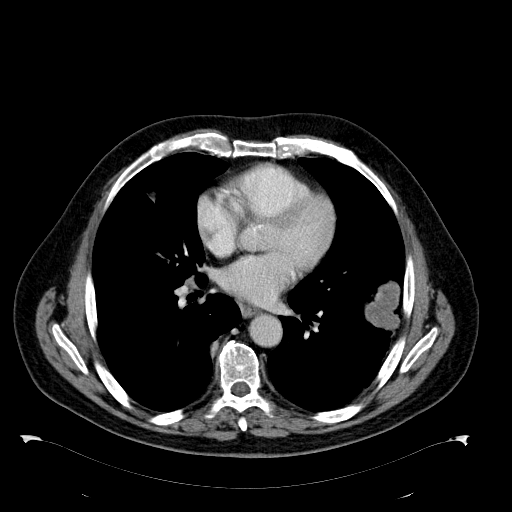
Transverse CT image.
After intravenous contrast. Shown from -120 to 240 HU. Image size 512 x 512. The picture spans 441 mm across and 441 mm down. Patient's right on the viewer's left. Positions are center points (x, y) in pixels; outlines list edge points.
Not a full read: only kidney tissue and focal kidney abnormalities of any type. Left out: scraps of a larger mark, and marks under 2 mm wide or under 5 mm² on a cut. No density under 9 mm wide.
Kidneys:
The slice lies above the level of the kidneys, by roughly 9 cm; no kidney tissue is cut.